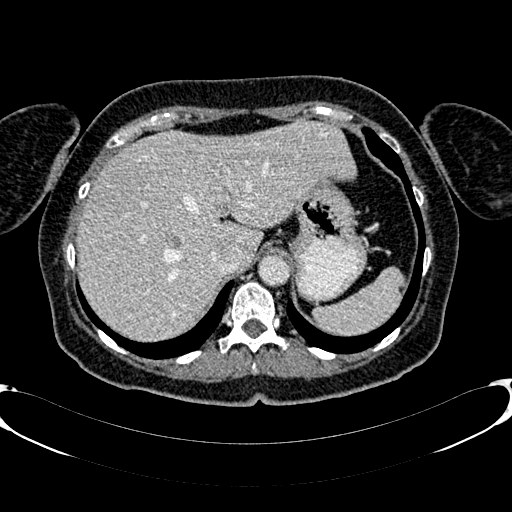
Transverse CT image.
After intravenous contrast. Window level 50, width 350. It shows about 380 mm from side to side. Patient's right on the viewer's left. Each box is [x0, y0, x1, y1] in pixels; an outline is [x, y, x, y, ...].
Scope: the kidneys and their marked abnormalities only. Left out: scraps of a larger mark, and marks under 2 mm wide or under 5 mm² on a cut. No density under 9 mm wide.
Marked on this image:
This slice is roughly 4 cm above the level of the kidney and shows no kidney.